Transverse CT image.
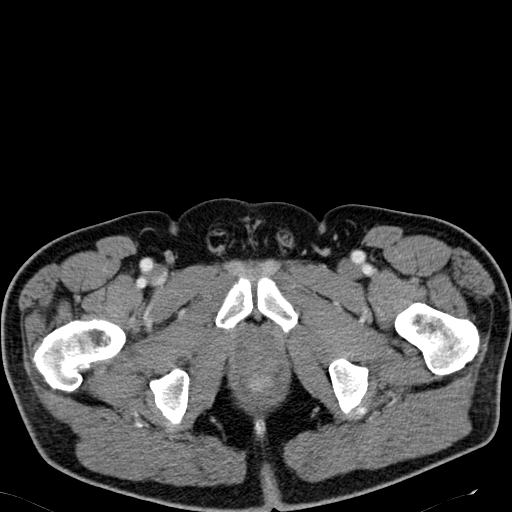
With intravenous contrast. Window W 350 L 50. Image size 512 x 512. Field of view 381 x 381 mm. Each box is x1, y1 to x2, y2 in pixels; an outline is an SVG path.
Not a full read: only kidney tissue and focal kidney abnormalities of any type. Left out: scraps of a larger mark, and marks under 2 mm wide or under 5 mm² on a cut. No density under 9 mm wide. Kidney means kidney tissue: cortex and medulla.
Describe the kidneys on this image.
This slice is about 24 cm below the level of the kidneys and shows no kidney.